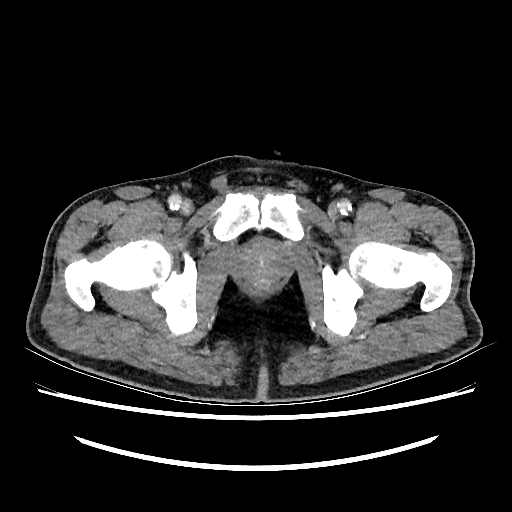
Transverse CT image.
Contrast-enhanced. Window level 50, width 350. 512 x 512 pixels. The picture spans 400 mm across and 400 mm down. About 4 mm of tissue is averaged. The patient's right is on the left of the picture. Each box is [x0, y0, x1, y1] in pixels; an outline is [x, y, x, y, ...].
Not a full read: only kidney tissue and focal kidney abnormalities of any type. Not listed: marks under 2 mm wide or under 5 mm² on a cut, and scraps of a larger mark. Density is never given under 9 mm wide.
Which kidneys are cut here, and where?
This slice is roughly 19 cm below the level of the kidneys and shows no kidney.
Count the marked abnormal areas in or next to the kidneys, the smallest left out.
None.